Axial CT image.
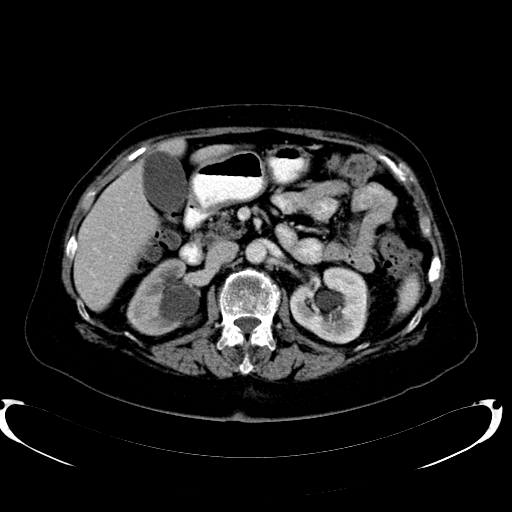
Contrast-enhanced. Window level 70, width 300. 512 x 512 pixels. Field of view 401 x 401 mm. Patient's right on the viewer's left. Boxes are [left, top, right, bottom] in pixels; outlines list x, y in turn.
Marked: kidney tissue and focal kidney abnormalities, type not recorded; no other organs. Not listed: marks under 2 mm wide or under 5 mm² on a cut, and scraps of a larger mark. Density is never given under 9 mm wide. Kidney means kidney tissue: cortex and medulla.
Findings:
Right kidney tissue: outline [167, 259, 177, 259, 181, 262, 184, 262, 185, 275, 183, 277, 175, 278, 174, 280, 171, 280, 166, 283, 165, 289, 163, 290, 163, 299, 161, 302, 160, 309, 164, 317, 171, 321, 180, 322, 178, 324, 179, 327, 173, 331, 166, 333, 165, 335, 144, 335, 143, 333, 139, 332, 136, 328, 134, 328, 133, 325, 129, 322, 128, 308, 130, 300, 133, 298, 140, 282, 158, 264, 164, 262], at the level of its middle third. Left kidney tissue: outline [329, 268, 345, 268, 358, 273, 363, 277, 366, 289, 368, 290, 368, 312, 366, 313, 366, 322, 363, 332, 355, 340, 346, 343, 337, 343, 323, 340, 322, 338, 315, 335, 309, 329, 297, 323, 290, 309, 290, 299, 292, 294, 300, 286, 308, 286, 313, 290, 313, 295, 310, 295, 306, 300, 306, 305, 313, 312, 322, 315, 325, 319, 334, 319, 336, 317, 338, 318, 341, 316, 341, 310, 343, 307, 343, 296, 339, 291, 329, 289, 326, 283, 324, 282, 324, 271, 326, 271].
No focal abnormality is marked in either kidney on this image.